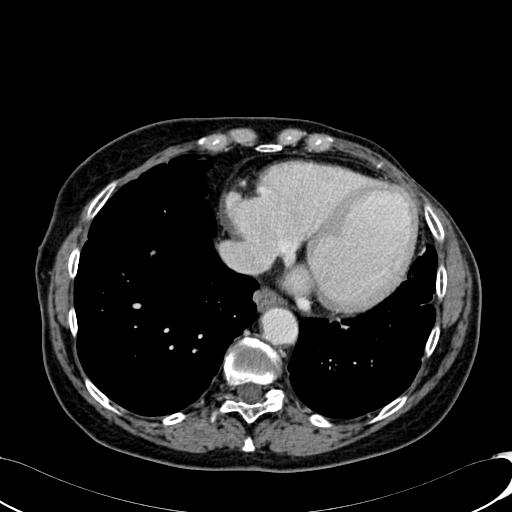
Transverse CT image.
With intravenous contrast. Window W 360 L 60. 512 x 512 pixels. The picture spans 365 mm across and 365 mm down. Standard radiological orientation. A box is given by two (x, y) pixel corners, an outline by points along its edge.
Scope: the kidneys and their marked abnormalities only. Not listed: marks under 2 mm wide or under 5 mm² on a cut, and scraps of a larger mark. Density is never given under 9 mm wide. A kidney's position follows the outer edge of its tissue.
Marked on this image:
The slice lies above the level of the kidneys, by roughly 5 cm; no kidney tissue is cut.